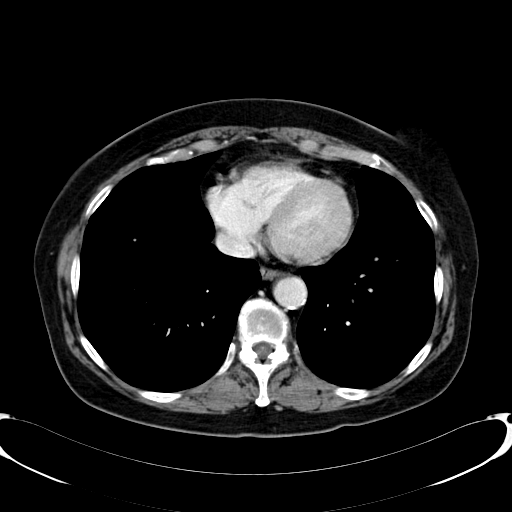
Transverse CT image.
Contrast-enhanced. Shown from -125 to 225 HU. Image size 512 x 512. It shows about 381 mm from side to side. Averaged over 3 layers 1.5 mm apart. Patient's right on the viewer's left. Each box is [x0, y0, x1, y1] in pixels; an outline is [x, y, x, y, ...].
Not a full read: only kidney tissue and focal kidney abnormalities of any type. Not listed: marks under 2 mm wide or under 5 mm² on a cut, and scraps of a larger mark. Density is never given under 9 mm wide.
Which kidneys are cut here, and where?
The slice lies above the level of the kidney, by roughly 6 cm; no kidney tissue is cut.
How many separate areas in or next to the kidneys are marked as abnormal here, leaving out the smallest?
None.